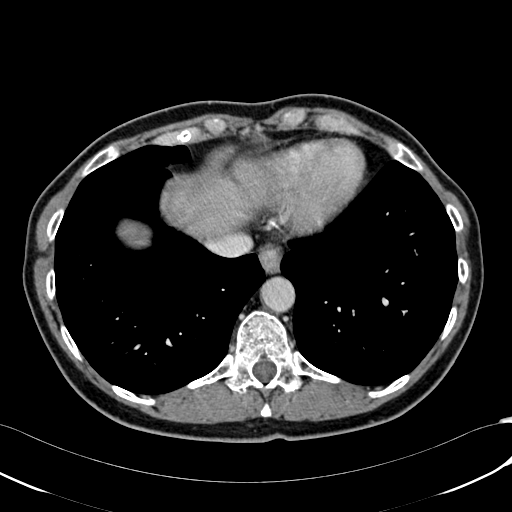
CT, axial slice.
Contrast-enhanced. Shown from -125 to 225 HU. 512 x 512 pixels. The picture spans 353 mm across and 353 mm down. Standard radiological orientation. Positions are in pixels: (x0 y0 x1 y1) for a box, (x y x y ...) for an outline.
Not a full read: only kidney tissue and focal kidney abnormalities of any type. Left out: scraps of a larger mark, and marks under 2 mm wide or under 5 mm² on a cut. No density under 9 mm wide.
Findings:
The slice lies above the level of the kidneys, by about 5 cm; no kidney tissue is cut.